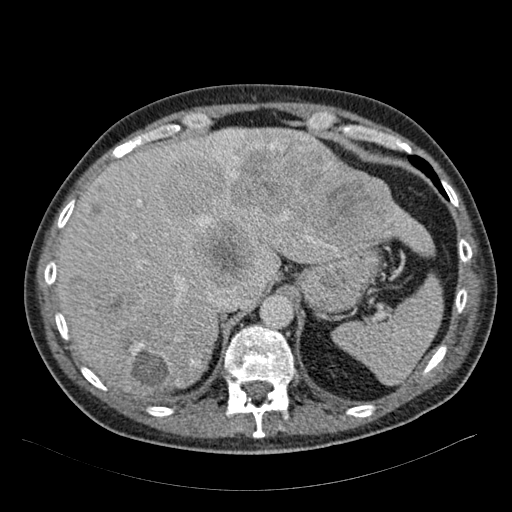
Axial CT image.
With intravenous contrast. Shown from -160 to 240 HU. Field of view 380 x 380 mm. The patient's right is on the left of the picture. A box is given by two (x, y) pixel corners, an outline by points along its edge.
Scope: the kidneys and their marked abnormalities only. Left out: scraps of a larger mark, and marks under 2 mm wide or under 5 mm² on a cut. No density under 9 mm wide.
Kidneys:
The slice lies above the level of the kidneys, by less than 3 cm; no kidney tissue is cut.